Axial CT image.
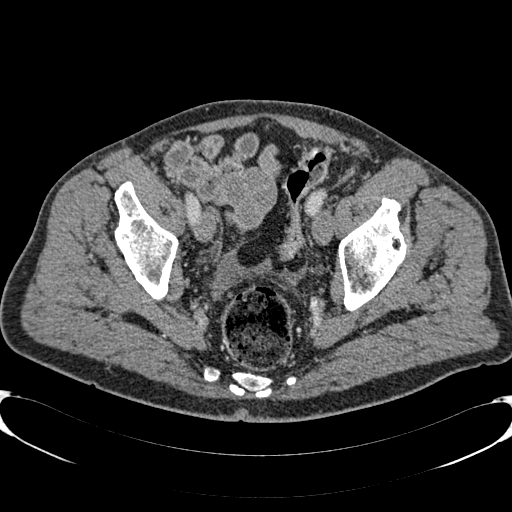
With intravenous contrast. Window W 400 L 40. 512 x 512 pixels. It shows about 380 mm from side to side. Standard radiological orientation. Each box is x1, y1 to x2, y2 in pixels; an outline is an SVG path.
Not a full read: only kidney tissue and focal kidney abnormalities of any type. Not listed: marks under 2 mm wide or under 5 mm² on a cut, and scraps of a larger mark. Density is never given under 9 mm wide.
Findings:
The slice lies below the level of the kidneys, by about 13 cm; no kidney tissue is cut.